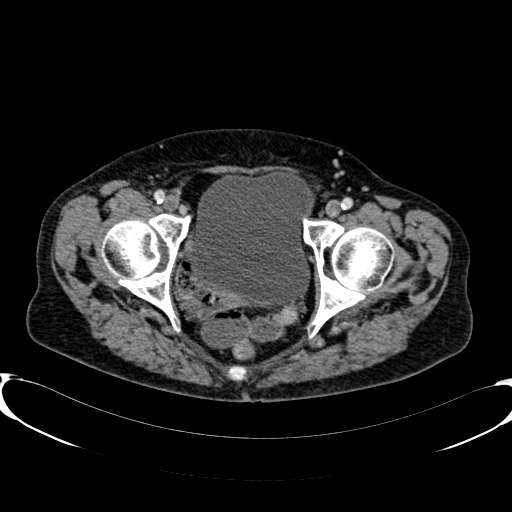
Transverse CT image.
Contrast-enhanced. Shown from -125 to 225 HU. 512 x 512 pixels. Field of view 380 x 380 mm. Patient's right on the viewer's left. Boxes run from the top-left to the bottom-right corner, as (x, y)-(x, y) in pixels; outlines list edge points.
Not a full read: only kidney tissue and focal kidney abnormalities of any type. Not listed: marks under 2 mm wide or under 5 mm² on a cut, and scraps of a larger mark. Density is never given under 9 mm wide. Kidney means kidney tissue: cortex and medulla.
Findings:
This slice is about 12 cm below the level of the kidney and shows no kidney.